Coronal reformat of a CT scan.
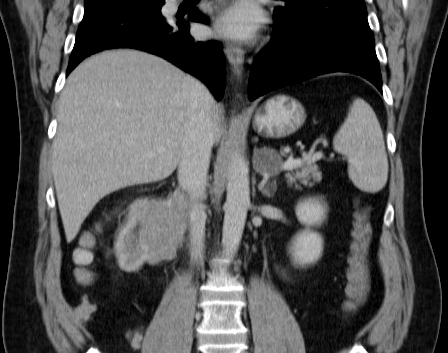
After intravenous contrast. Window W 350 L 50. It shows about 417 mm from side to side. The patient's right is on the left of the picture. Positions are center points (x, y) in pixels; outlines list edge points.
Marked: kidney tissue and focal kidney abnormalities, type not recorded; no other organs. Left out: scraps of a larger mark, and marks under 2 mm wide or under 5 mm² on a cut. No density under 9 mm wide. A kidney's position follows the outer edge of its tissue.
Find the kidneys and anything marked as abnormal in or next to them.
Right kidney tissue: outline (140, 199) (158, 201) (156, 204) (157, 206) (154, 206) (153, 209) (149, 211) (152, 212) (150, 217) (147, 219) (148, 221) (145, 223) (149, 225) (146, 234) (148, 235) (147, 237) (149, 239) (148, 245) (144, 246) (150, 247) (149, 248) (151, 250) (151, 256) (148, 260) (150, 264) (144, 263) (139, 270) (128, 272) (121, 269) (118, 264) (115, 243) (120, 228) (127, 216) (129, 207) (135, 201). Left kidney tissue: outline (314, 199) (321, 201) (326, 209) (325, 218) (315, 230) (319, 234) (321, 241) (321, 250) (319, 256) (314, 262) (298, 263) (292, 256) (291, 249) (298, 235) (303, 230) (304, 226) (299, 222) (296, 209) (297, 205) (302, 201).
The right kidney has a lesion of 72 x 39 mm, medial part, outline (174, 190) (182, 193) (187, 204) (185, 218) (185, 221) (187, 223) (184, 228) (185, 234) (182, 236) (183, 239) (178, 249) (170, 258) (170, 260) (156, 265) (148, 261) (151, 254) (151, 251) (148, 246) (144, 246) (148, 243) (149, 240) (147, 237) (149, 236) (146, 235) (148, 231) (147, 227) (149, 226) (144, 222) (150, 220) (146, 219) (149, 217) (152, 212) (151, 211) (149, 211) (153, 209) (153, 206) (157, 205) (156, 203) (158, 200) (165, 199); about 65 HU inside, similar to the adjacent parenchyma (65 HU).
No lesion is recorded in the left kidney on this cut.